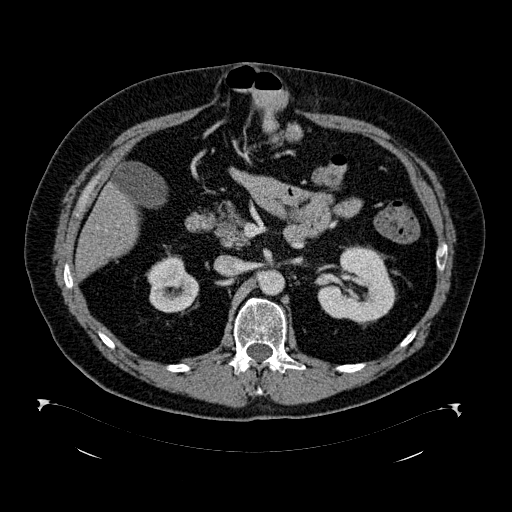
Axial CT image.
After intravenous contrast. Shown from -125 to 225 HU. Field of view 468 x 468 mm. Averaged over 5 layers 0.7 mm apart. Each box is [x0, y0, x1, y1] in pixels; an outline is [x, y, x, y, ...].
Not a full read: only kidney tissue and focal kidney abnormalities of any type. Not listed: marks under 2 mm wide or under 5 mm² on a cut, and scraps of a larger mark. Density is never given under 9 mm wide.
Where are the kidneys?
Right kidney tissue: outline [169, 258, 181, 259, 184, 263, 185, 271, 195, 278, 199, 285, 198, 293, 194, 301, 188, 307, 178, 312, 164, 312, 158, 310, 150, 302, 151, 285, 148, 279, 148, 274, 155, 265]; the slice crosses its upper pole. Left kidney tissue: outline [351, 248, 365, 248, 380, 257, 385, 264, 389, 278, 395, 291, 395, 302, 393, 306, 382, 317, 374, 321, 355, 322, 347, 319, 336, 318, 328, 313, 318, 300, 318, 291, 320, 289, 335, 285, 340, 289, 345, 296, 347, 295, 357, 297, 363, 301, 366, 300, 368, 291, 366, 287, 359, 283, 357, 278, 353, 274, 344, 272, 340, 265, 341, 255, 347, 249].
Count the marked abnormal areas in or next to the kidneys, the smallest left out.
None.
No focal lesion is recorded in either kidney on this cut.